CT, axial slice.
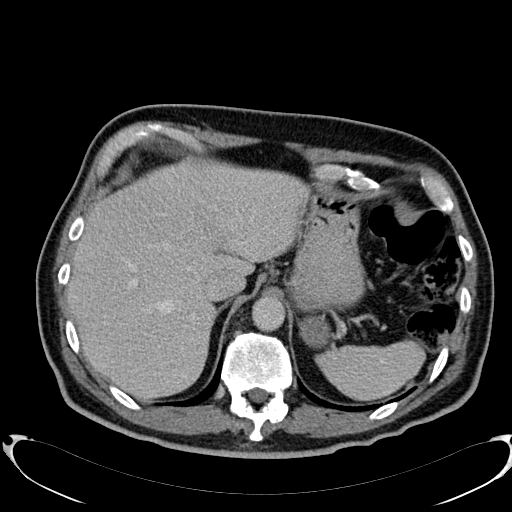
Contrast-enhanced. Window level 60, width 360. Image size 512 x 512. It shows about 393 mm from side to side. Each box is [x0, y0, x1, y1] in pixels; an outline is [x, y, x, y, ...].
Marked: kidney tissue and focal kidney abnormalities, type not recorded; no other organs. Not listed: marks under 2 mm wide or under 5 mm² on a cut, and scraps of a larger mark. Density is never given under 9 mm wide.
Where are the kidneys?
This slice is roughly 3 cm above the level of the kidneys and shows no kidney.
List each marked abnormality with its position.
None.